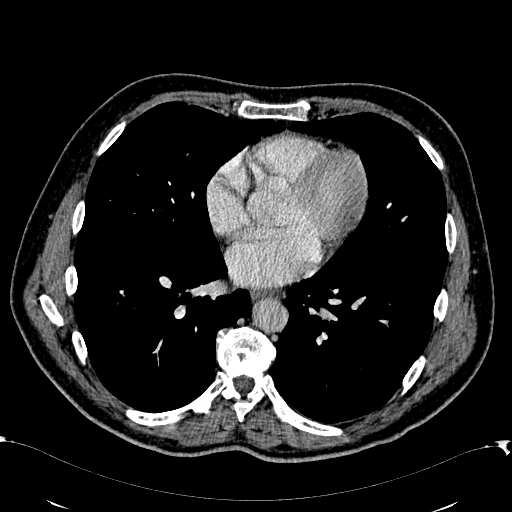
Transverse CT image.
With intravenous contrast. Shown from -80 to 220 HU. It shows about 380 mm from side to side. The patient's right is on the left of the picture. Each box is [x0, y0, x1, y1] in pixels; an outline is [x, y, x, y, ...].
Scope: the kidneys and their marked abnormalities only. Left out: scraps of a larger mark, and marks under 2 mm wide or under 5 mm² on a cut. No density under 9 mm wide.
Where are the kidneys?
This slice is about 8 cm above the level of the kidneys and shows no kidney.
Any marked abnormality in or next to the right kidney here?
No.
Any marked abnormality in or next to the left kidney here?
No.